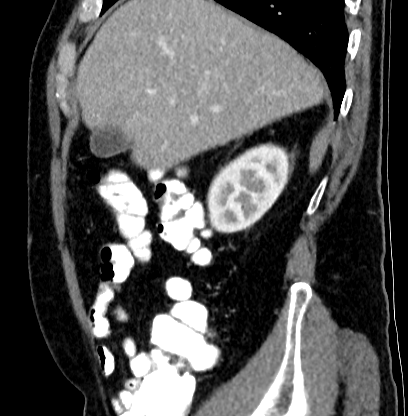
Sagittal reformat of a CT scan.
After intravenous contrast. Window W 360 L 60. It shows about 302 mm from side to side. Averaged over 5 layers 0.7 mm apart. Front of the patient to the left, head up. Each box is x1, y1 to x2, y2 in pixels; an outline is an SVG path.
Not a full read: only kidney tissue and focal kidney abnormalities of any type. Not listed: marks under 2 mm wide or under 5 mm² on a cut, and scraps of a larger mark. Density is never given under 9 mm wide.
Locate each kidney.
Right kidney x1=206 y1=143 x2=291 y2=236.
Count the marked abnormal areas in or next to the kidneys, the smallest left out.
None to list on this cut.